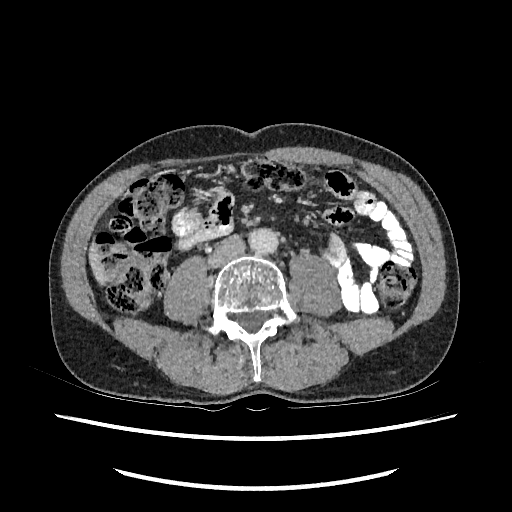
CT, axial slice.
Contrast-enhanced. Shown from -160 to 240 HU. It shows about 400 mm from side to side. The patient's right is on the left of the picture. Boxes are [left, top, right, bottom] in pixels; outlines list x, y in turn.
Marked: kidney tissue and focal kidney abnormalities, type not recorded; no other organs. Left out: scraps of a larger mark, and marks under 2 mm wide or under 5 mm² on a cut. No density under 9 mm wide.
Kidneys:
This slice is less than 3 cm below the level of the kidneys and shows no kidney.